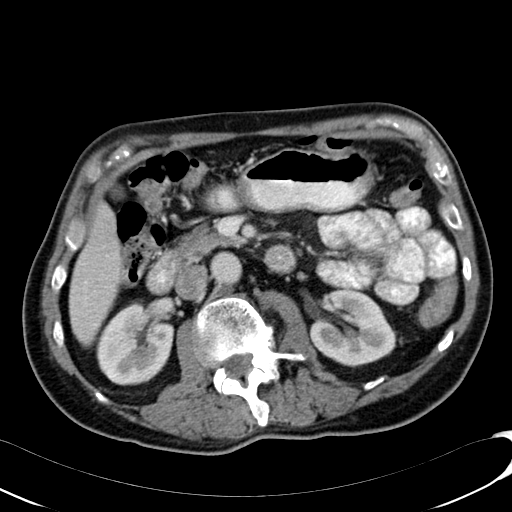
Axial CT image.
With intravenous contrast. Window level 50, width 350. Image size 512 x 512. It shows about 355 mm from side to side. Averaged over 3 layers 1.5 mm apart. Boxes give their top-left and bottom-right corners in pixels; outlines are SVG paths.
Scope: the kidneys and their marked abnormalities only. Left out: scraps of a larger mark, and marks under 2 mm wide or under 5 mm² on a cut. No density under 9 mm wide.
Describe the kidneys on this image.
Right kidney tissue: outline M133 305L143 306L141 311L142 318L139 322V325L129 338V340L132 344L140 352H142L146 348L154 330L159 325L167 324L171 326L173 331L170 341V351L165 361L152 377L132 383H117L113 381L111 377L104 372L100 365V342L112 320L121 311L128 306Z; the slice crosses its mid portion. Left kidney tissue: outline M336 292H355L367 296L374 302L382 310L387 320V323L392 331H394V334L396 336L394 347L384 355L359 365H350L339 362L322 351L311 337V329L314 323L326 321L335 329L342 331L346 334H353L358 331L357 324L350 317V315L346 311L338 310L333 306L330 297L333 293Z, at the level of its mid portion.
No focal abnormality is marked in either kidney on this image.